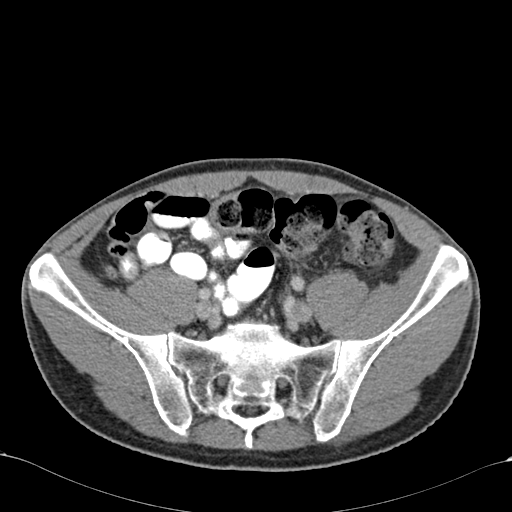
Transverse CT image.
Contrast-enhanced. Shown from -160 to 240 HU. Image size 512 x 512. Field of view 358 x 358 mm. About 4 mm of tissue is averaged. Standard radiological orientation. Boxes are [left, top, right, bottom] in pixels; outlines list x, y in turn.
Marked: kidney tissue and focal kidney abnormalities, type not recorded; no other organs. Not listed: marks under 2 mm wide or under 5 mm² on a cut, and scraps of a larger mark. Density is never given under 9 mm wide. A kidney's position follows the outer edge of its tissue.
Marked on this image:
This slice is about 7 cm below the level of the kidney and shows no kidney.